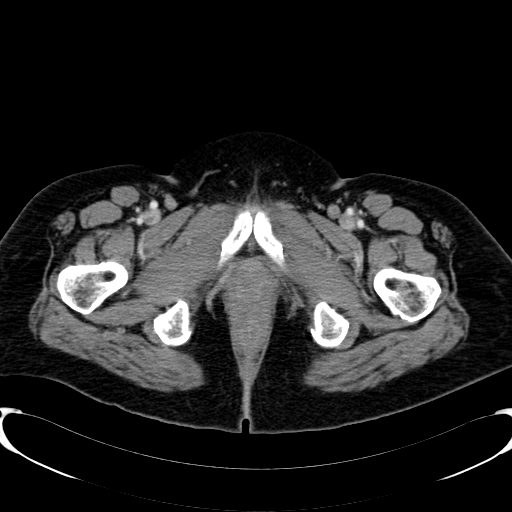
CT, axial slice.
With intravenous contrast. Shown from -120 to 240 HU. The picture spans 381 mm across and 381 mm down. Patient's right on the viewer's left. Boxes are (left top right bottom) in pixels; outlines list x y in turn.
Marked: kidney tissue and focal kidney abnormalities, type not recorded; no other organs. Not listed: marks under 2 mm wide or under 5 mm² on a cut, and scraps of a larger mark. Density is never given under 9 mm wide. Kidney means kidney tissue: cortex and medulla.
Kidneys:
The slice lies below the level of the kidneys, by about 20 cm; no kidney tissue is cut.